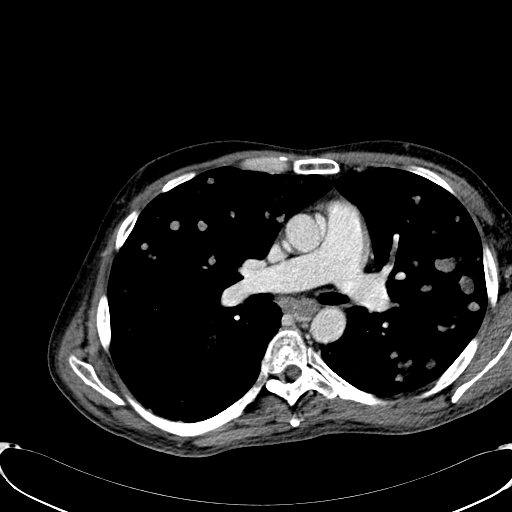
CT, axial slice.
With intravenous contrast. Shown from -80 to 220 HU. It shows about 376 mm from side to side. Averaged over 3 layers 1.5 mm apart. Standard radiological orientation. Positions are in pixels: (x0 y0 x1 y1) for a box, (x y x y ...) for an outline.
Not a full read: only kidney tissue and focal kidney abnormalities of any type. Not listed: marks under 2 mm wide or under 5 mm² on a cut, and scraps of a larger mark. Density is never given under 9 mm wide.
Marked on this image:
No kidney is on this slice, which lies roughly 15 cm above the level of the kidneys.